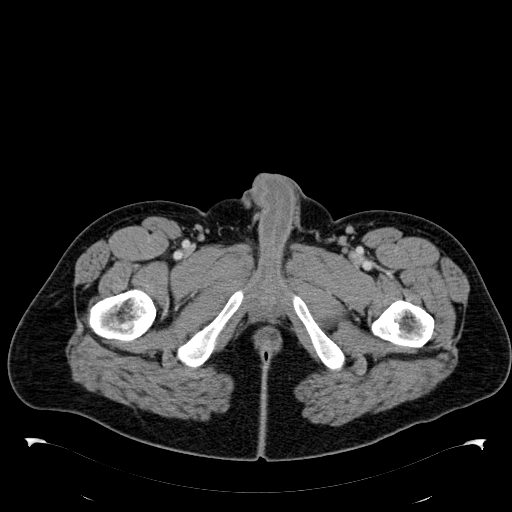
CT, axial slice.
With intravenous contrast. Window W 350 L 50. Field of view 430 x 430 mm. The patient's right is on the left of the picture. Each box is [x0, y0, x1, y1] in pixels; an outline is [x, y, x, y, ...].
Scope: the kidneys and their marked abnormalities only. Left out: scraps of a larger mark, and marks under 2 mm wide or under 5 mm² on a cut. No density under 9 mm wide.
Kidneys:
No kidney is on this slice, which lies about 26 cm below the level of the kidneys.